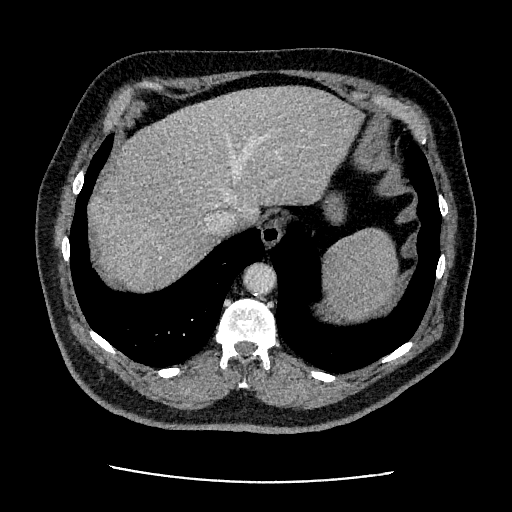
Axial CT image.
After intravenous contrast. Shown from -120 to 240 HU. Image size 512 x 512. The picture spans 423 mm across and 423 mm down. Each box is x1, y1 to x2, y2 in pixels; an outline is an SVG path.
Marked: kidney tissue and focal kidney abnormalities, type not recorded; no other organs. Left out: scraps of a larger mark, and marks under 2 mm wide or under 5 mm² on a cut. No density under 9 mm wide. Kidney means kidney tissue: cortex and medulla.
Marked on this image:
The slice lies above the level of the kidneys, by about 4 cm; no kidney tissue is cut.